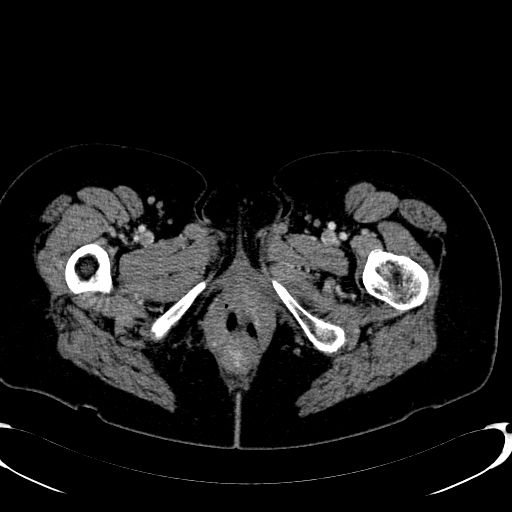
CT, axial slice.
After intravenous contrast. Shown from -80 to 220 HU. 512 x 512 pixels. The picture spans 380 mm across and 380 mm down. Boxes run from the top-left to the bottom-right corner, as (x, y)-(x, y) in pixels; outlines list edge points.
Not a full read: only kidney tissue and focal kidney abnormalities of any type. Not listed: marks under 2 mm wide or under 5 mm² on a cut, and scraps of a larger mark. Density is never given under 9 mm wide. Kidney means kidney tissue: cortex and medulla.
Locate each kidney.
No kidney is on this slice, which lies roughly 21 cm below the level of the kidneys.
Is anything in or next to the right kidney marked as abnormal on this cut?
No.
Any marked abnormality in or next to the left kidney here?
No.